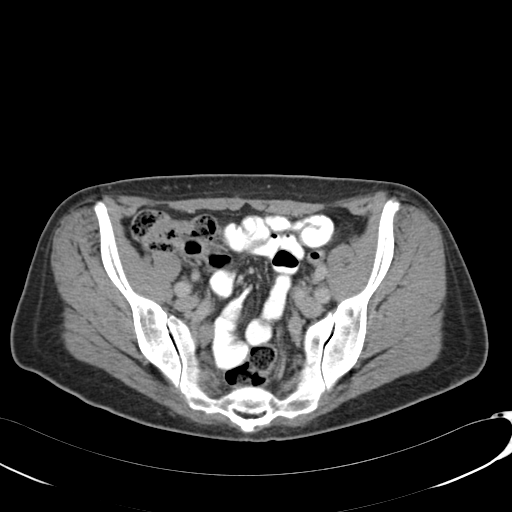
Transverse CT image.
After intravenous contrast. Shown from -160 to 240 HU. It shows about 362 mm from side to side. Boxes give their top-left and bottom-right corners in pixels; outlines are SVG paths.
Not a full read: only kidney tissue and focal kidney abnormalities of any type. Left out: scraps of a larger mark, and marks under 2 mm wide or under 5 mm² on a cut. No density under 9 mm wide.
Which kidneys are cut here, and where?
No kidney is on this slice, which lies about 11 cm below the level of the kidneys.
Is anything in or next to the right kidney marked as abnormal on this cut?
No.
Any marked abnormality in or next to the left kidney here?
No.